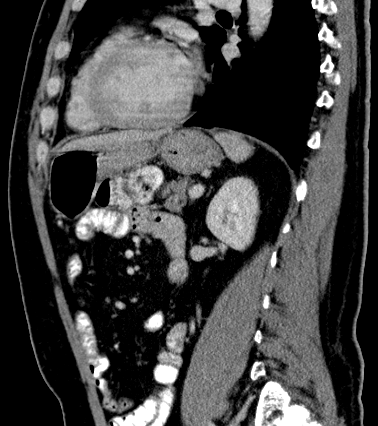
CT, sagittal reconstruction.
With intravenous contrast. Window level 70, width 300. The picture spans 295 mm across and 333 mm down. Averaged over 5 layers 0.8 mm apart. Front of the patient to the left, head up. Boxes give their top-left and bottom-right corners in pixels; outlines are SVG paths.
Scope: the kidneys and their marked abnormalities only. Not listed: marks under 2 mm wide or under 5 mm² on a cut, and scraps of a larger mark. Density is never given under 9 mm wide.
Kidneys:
The left renal parenchyma is at x1=205 y1=175 x2=260 y2=253.
The left kidney shows no marked focal abnormality here.